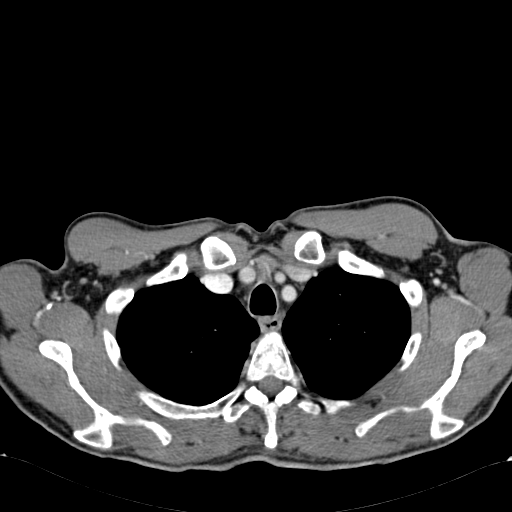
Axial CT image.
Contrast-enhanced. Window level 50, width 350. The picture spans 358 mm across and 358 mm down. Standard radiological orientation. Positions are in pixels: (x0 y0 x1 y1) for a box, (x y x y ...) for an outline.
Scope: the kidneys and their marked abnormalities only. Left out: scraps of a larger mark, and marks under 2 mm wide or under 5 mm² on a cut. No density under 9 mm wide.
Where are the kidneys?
This slice is roughly 23 cm above the level of the kidney and shows no kidney.
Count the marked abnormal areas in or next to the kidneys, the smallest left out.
None.